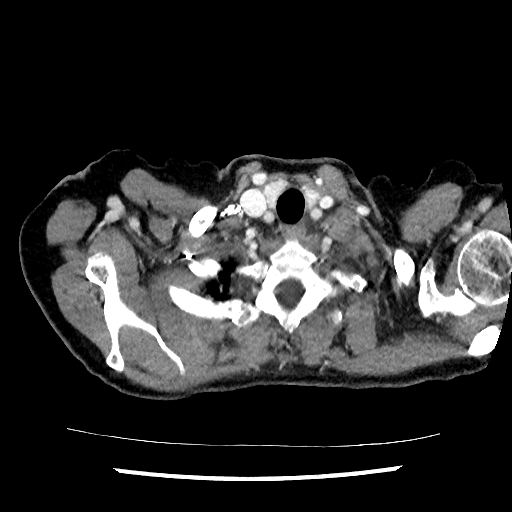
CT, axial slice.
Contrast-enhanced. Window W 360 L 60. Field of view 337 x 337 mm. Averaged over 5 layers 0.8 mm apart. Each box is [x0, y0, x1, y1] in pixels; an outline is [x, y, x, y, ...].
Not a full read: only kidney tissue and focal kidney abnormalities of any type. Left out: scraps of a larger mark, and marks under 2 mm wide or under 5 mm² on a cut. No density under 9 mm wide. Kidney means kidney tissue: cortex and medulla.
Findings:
The slice lies above the level of the kidneys, by roughly 27 cm; no kidney tissue is cut.